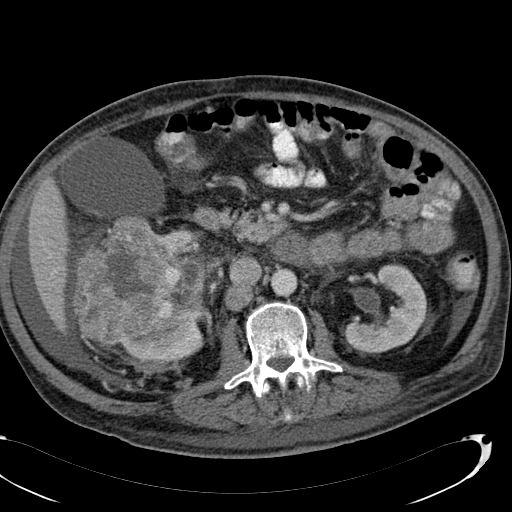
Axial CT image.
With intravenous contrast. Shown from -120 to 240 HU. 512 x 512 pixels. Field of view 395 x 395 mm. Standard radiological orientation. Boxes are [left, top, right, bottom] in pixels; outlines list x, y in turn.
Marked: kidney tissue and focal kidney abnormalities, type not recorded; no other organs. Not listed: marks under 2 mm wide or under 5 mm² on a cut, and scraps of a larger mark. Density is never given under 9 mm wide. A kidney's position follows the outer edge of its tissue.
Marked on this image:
Right kidney tissue: in two parts, outline [175, 287, 175, 295, 177, 297, 183, 313, 195, 322, 200, 332, 202, 338, 202, 347, 193, 355, 184, 360, 179, 360, 176, 362, 164, 362, 154, 360, 134, 361, 134, 357, 126, 352, 123, 344, 133, 341, 149, 339, 157, 334, 163, 324, 169, 319, 172, 314, 172, 302, 169, 298] and outline [182, 230, 191, 234, 199, 234, 201, 236, 201, 239, 193, 252, 184, 261, 181, 273, 178, 273, 177, 261, 172, 249, 158, 234, 167, 235]. The left renal parenchyma is at [344, 264, 429, 355], cut through its mid portion.
102 x 79 mm focal lesion of the right kidney, outline [128, 216, 139, 216, 146, 219, 150, 223, 154, 231, 172, 248, 175, 254, 177, 260, 179, 280, 169, 297, 172, 301, 172, 315, 169, 320, 163, 325, 157, 335, 153, 338, 129, 342, 125, 344, 101, 344, 84, 337, 80, 332, 75, 320, 74, 301, 77, 289, 78, 267, 83, 256, 90, 249, 100, 244, 106, 238, 112, 230, 115, 223, 118, 220]; about 60 HU inside, close to the kidney tissue beside it (about 65 HU). The right kidney has a focal lesion of 32 x 12 mm, at [134, 359, 177, 376]; attenuation near 40 HU, hypodense to the adjacent parenchyma (100 HU).